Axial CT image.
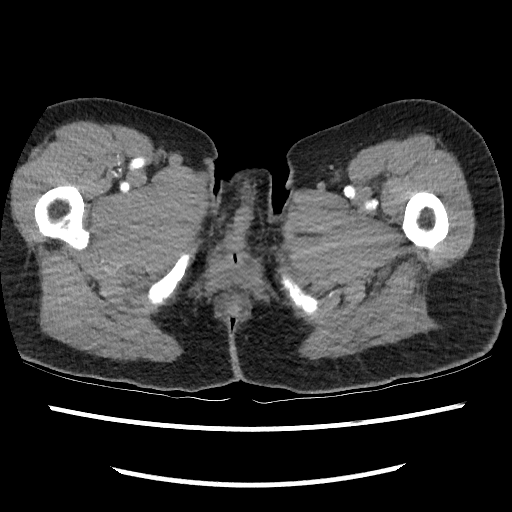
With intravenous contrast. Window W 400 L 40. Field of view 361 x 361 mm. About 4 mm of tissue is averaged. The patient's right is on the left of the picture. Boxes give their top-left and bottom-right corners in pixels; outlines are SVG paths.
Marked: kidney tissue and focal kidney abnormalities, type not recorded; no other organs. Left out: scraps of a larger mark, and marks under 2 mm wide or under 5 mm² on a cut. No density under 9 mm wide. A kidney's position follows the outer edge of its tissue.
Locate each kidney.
The slice lies below the level of the kidneys, by roughly 21 cm; no kidney tissue is cut.
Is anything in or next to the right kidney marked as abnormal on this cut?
No.
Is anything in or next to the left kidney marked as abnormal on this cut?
No.